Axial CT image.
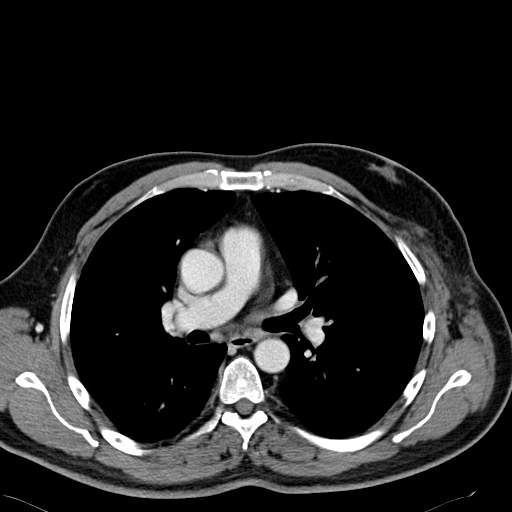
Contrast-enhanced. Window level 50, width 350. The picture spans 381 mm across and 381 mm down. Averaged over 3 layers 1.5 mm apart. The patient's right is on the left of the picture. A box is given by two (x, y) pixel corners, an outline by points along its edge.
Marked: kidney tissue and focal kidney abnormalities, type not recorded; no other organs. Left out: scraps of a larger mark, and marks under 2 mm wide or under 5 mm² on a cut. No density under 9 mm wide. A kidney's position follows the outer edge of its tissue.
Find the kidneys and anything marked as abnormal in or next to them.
No kidney is on this slice, which lies about 15 cm above the level of the kidneys.